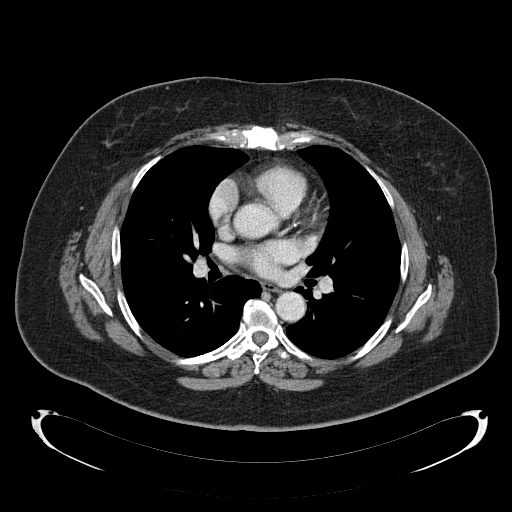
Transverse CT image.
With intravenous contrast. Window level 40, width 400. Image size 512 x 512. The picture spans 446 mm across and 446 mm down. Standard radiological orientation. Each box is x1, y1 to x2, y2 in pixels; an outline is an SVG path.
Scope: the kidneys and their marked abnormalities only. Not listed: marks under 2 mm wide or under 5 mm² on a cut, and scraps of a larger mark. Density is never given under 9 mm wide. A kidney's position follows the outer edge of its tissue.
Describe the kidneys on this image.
The slice lies above the level of the kidneys, by roughly 14 cm; no kidney tissue is cut.